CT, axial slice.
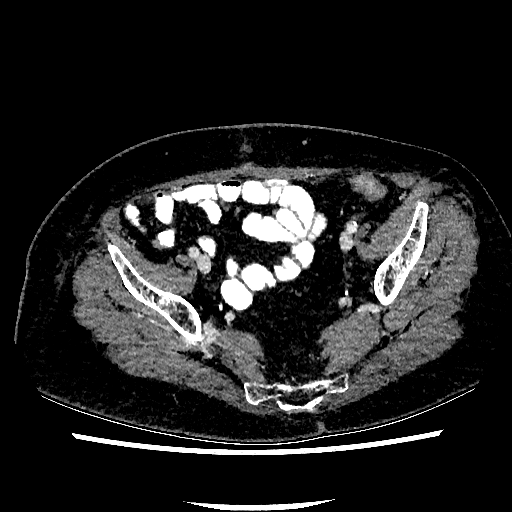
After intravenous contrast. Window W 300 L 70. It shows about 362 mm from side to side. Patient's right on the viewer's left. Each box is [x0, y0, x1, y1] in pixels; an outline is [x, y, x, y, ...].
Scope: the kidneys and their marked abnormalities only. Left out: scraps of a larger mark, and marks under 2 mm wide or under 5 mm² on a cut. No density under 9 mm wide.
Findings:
No kidney is on this slice, which lies roughly 10 cm below the level of the kidneys.